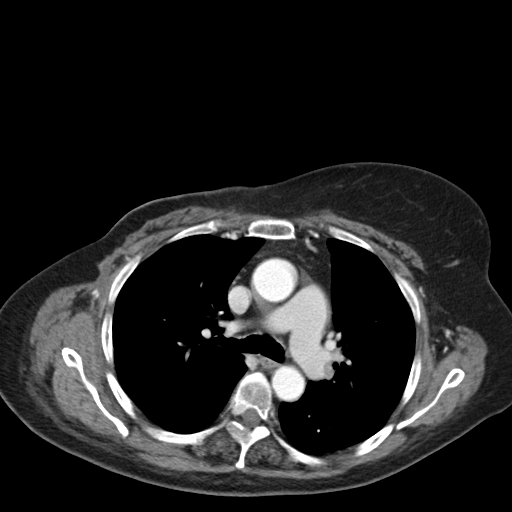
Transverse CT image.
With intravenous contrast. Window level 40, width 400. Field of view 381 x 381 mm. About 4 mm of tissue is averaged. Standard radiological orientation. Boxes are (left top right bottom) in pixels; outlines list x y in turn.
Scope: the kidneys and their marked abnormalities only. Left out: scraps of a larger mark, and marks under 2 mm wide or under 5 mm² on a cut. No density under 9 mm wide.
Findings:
This slice is about 13 cm above the level of the kidneys and shows no kidney.